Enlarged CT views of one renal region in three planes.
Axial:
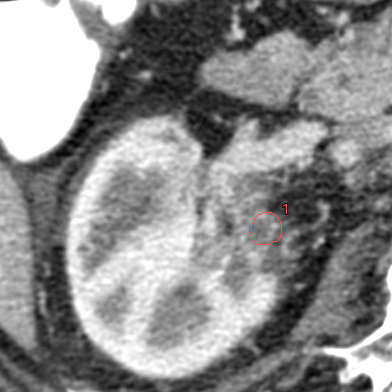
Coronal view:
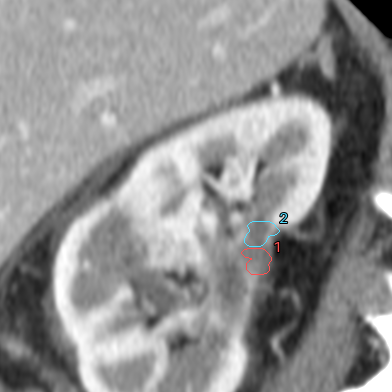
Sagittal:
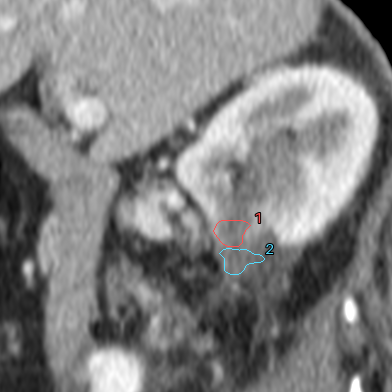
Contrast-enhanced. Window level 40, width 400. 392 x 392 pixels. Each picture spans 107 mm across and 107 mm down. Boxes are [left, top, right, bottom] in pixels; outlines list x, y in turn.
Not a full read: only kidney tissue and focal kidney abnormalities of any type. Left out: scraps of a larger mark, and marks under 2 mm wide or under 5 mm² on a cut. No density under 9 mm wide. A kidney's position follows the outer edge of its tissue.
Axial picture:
Right kidney tissue: outline [156, 119, 174, 121, 189, 131, 202, 154, 206, 172, 237, 172, 250, 178, 249, 182, 238, 182, 236, 184, 220, 184, 215, 187, 202, 186, 204, 192, 240, 192, 206, 194, 202, 198, 200, 246, 207, 250, 220, 240, 231, 238, 249, 227, 253, 230, 251, 234, 253, 239, 258, 243, 270, 243, 281, 238, 280, 266, 287, 278, 284, 296, 264, 323, 253, 332, 242, 335, 225, 352, 213, 357, 206, 364, 189, 374, 180, 376, 142, 376, 137, 374, 122, 366, 94, 340, 76, 310, 73, 281, 68, 271, 68, 232, 73, 222, 73, 202, 83, 183, 90, 176, 93, 165, 122, 134, 139, 124], at the level of its interpolar region.
1. 9 mm focal lesion of the right kidney, medial part.
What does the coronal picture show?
Right kidney tissue: outline [275, 95, 294, 95, 307, 99, 330, 114, 331, 144, 326, 159, 321, 192, 294, 228, 280, 232, 269, 223, 253, 222, 249, 203, 253, 199, 249, 196, 224, 195, 217, 186, 209, 187, 203, 196, 199, 220, 201, 231, 206, 234, 234, 234, 246, 229, 249, 232, 246, 243, 251, 245, 251, 250, 244, 253, 254, 257, 249, 265, 249, 269, 260, 274, 257, 280, 257, 287, 253, 292, 251, 308, 243, 319, 241, 331, 248, 359, 237, 390, 235, 391, 87, 391, 73, 337, 57, 306, 52, 283, 57, 253, 74, 220, 97, 202, 119, 190, 128, 178, 133, 164, 142, 153, 173, 139, 187, 129, 215, 115] (partly outside the picture).
1. The right kidney has a focal lesion of 8 mm, medial interpolar region.
2. 9 mm focal lesion of the right kidney, medial interpolar region.
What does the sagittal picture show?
Right kidney tissue: in three parts, outline [114, 345, 125, 347, 137, 359, 141, 368, 140, 391, 95, 391, 90, 376, 90, 358, 98, 351], [102, 262, 144, 303] and outline [300, 63, 339, 65, 366, 88, 379, 115, 379, 124, 374, 138, 373, 150, 361, 182, 349, 202, 335, 218, 323, 226, 322, 232, 316, 235, 298, 255, 290, 266, 286, 278, 274, 287, 251, 287, 241, 282, 239, 275, 243, 272, 247, 262, 258, 261, 262, 259, 247, 252, 222, 251, 220, 249, 221, 241, 228, 244, 237, 244, 239, 236, 247, 226, 241, 223, 218, 223, 205, 212, 189, 193, 179, 176, 177, 159, 180, 153, 185, 151, 197, 138, 213, 115, 234, 97, 267, 76, 290, 65].
1. The right kidney has a focal lesion of 9 mm, anterior interpolar region.
2. The right kidney has a focal lesion of 11 mm, interpolar region.
The focal lesion at [249, 212, 282, 245] (axial), [244, 221, 280, 247] (coronal) and [213, 220, 251, 247] (sagittal) is one and the same: right kidney, medial interpolar region, transverse 9 mm, AP 9 mm, craniocaudal 6 mm.